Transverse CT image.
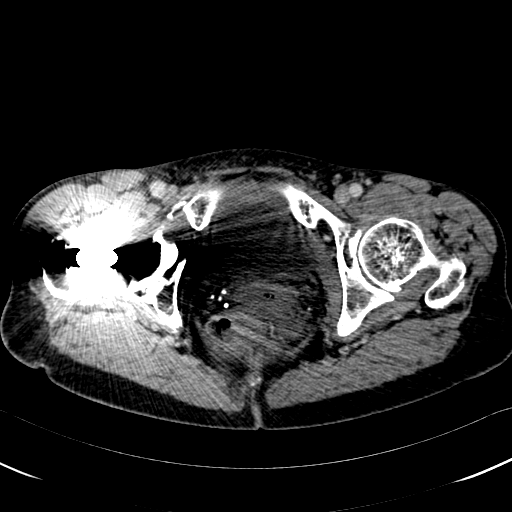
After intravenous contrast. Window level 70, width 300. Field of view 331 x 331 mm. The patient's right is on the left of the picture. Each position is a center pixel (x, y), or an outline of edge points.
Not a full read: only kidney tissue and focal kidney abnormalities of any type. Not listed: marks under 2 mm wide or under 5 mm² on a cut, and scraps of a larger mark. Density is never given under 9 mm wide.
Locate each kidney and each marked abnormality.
The slice lies below the level of the kidneys, by about 12 cm; no kidney tissue is cut.